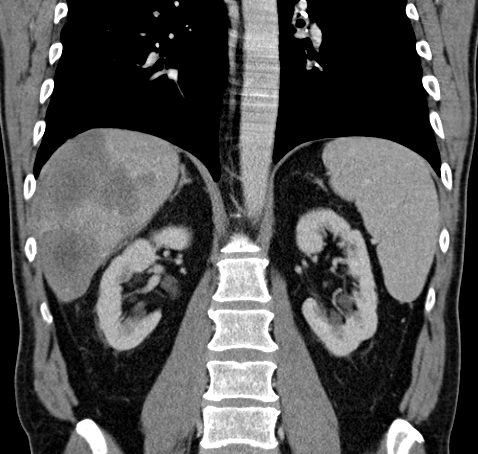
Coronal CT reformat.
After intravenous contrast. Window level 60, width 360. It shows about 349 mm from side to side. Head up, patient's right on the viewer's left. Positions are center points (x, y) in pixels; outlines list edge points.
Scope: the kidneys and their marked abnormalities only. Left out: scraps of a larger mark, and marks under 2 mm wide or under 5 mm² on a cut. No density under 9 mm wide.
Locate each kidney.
Right kidney tissue: outline (170, 227) (181, 227) (189, 231) (190, 238) (188, 246) (185, 249) (181, 250) (169, 248) (158, 248) (156, 252) (157, 256) (149, 265) (148, 268) (141, 273) (135, 274) (127, 282) (125, 282) (122, 285) (121, 290) (122, 315) (123, 320) (125, 322) (139, 318) (155, 311) (160, 312) (159, 323) (139, 346) (134, 349) (126, 351) (116, 350) (108, 343) (101, 330) (97, 314) (97, 301) (100, 293) (101, 280) (104, 273) (111, 263) (132, 243) (137, 240) (151, 240) (151, 244) (155, 248) (156, 248) (156, 243) (152, 241) (153, 236) (158, 232). Left kidney tissue: outline (317, 209) (328, 209) (335, 212) (343, 218) (351, 228) (360, 232) (367, 247) (371, 263) (372, 274) (374, 276) (375, 291) (378, 303) (376, 309) (376, 315) (378, 319) (377, 328) (374, 335) (370, 339) (362, 342) (353, 353) (346, 357) (336, 356) (327, 349) (313, 332) (302, 311) (304, 302) (308, 298) (314, 298) (318, 302) (323, 313) (329, 321) (332, 323) (343, 324) (346, 320) (346, 317) (352, 314) (357, 309) (357, 307) (353, 300) (353, 295) (359, 288) (359, 282) (349, 272) (349, 268) (346, 264) (347, 258) (345, 248) (341, 240) (332, 233) (328, 233) (322, 241) (322, 248) (320, 251) (316, 251) (313, 253) (303, 253) (298, 248) (298, 222) (306, 213).
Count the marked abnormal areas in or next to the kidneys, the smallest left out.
Two.
- Right renal focal abnormality, at center (153, 245); only its edge is cut here.
- Marked area at the sinus of the left kidney, at center (345, 301); lesion or part of the collecting system, not told apart; about 10 HU inside, close to water in density.